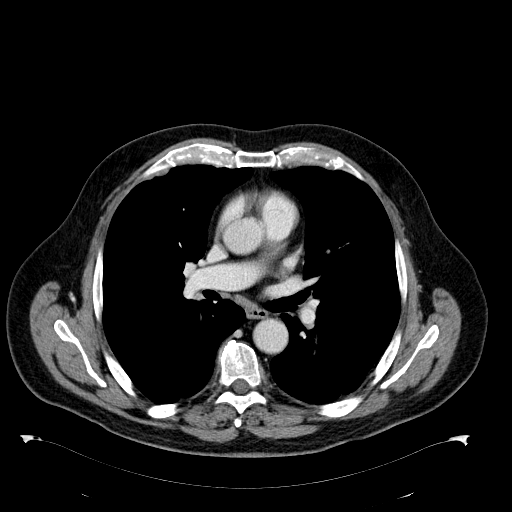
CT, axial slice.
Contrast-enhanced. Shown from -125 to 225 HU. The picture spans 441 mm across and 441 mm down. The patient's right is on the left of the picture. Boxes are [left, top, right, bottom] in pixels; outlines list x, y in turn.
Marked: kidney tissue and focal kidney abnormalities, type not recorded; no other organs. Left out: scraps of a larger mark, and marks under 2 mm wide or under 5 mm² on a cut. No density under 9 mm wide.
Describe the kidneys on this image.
This slice is roughly 12 cm above the level of the kidneys and shows no kidney.